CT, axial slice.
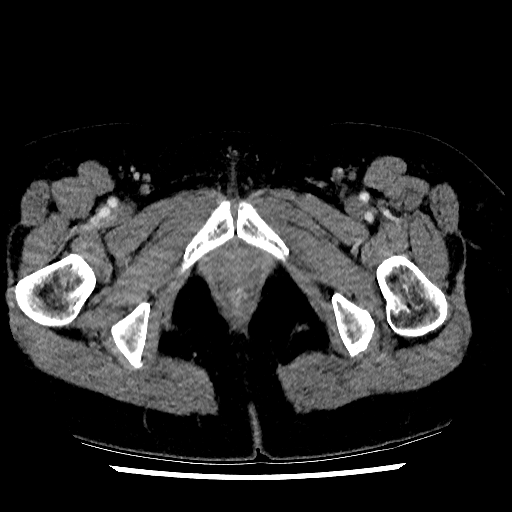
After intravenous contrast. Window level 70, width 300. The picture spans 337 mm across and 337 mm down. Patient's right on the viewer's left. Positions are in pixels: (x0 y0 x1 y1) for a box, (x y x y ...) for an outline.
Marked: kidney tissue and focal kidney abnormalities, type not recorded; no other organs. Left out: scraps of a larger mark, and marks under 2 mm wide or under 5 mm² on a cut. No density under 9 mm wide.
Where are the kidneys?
The slice lies below the level of the kidneys, by about 21 cm; no kidney tissue is cut.
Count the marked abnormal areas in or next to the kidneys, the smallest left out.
None.